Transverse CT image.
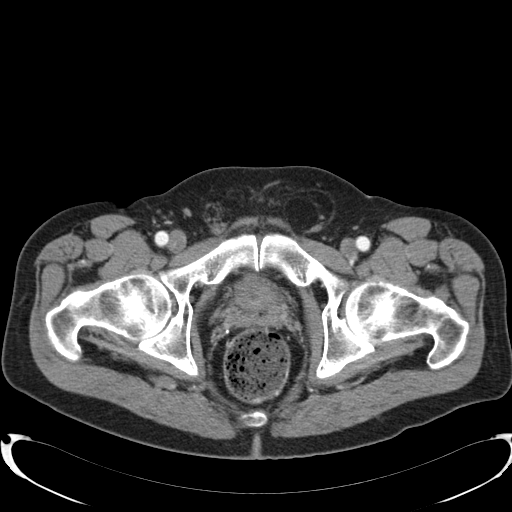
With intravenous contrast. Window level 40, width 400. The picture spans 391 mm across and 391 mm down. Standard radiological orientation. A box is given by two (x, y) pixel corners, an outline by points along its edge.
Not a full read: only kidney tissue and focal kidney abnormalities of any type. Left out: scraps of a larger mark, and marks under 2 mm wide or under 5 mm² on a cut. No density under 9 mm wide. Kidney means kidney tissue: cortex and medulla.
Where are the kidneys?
The slice lies below the level of the kidney, by about 17 cm; no kidney tissue is cut.
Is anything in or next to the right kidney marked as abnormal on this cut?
No.
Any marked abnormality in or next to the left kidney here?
No.